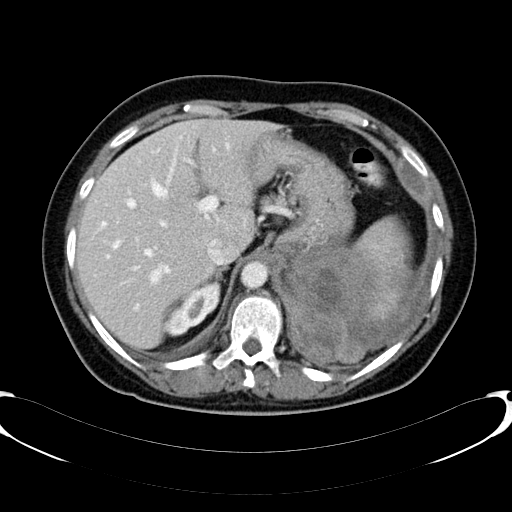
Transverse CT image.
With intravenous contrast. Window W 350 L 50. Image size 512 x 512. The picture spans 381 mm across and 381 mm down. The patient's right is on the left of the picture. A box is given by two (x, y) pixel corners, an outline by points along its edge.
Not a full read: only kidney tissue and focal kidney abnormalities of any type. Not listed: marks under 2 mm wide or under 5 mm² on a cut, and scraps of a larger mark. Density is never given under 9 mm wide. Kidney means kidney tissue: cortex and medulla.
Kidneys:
Right kidney tissue: outline (211, 283) (216, 283) (219, 286) (219, 301) (215, 309) (199, 325) (196, 327) (190, 327) (185, 333) (181, 335) (172, 335) (169, 333) (167, 330) (169, 316) (175, 309) (184, 302) (188, 296) (207, 284), at the level of its upper pole. The left kidney is not seen on this cut.
The right kidney shows no marked lesion here.